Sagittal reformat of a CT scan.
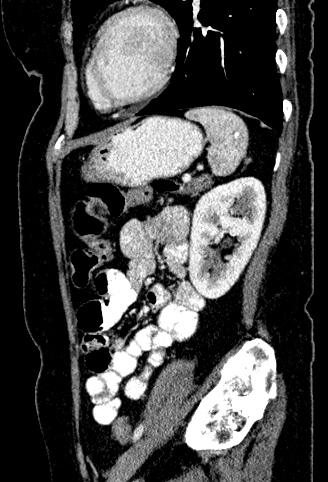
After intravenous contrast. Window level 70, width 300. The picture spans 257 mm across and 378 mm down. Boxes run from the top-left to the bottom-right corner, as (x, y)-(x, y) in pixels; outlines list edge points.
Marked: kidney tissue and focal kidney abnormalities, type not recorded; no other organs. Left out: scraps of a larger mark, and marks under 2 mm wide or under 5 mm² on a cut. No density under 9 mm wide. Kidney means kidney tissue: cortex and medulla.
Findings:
Left kidney (187, 176)-(268, 300).
The left kidney shows no marked lesion here.